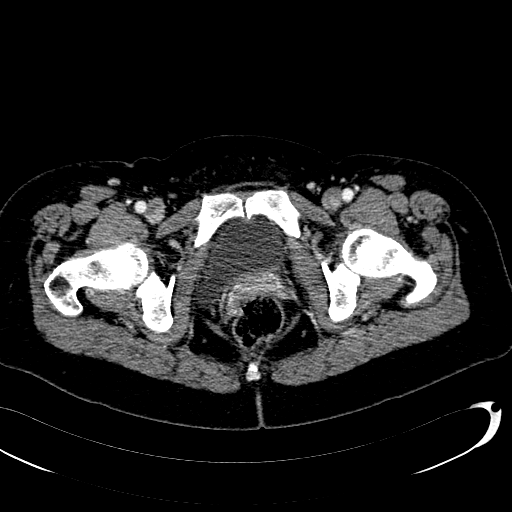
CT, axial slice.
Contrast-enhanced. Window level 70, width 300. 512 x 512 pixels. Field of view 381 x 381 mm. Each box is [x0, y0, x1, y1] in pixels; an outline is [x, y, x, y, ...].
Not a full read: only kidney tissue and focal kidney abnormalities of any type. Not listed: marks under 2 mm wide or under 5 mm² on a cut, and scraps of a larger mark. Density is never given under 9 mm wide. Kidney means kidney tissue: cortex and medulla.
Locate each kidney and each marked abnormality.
No kidney is on this slice, which lies about 16 cm below the level of the kidneys.